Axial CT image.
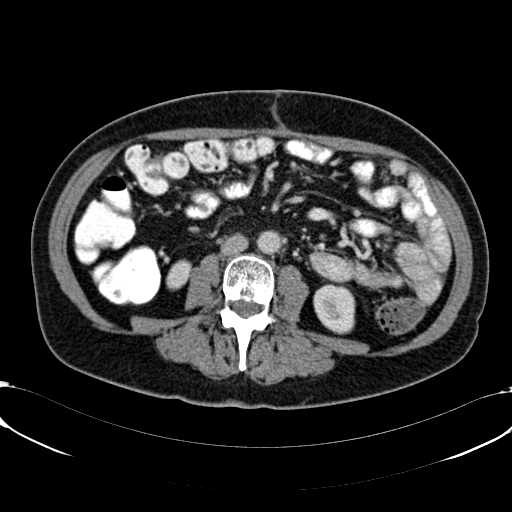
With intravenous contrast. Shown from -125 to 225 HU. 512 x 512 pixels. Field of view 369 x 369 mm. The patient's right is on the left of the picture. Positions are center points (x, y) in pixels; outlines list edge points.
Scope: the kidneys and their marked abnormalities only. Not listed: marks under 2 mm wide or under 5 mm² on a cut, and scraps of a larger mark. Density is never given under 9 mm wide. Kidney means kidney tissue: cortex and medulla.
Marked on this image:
Right kidney tissue: outline (178, 261) (187, 261) (190, 264) (191, 270) (186, 283) (180, 289) (169, 290) (167, 286) (168, 273) (171, 267), at the level of its lower pole. Left kidney tissue: outline (325, 285) (341, 286) (352, 293) (355, 301) (356, 312) (355, 325) (351, 332) (346, 334) (338, 334) (333, 332) (327, 329) (317, 317) (313, 306) (313, 295) (319, 288), cut through its lower pole.
No focal abnormality is marked in either kidney on this image.